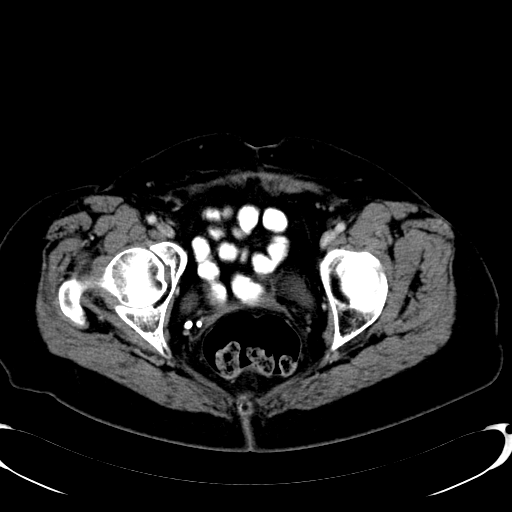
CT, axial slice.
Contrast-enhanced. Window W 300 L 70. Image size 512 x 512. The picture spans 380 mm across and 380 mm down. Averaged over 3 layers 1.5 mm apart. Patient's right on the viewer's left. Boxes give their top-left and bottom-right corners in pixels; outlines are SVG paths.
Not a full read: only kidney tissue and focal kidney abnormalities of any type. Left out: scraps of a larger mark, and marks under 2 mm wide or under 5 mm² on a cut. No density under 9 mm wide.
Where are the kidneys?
The slice lies below the level of the kidneys, by about 15 cm; no kidney tissue is cut.
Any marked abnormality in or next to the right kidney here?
No.
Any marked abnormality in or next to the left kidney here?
No.